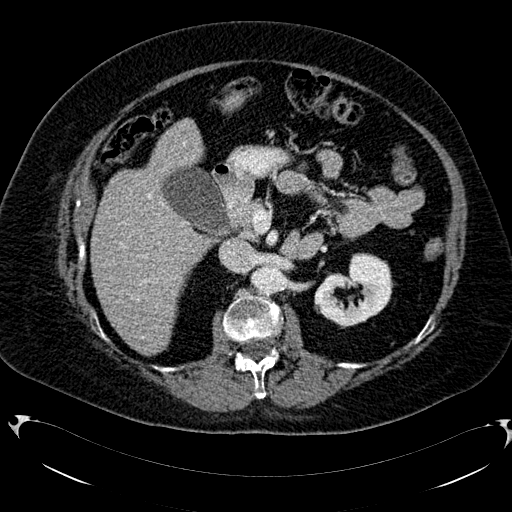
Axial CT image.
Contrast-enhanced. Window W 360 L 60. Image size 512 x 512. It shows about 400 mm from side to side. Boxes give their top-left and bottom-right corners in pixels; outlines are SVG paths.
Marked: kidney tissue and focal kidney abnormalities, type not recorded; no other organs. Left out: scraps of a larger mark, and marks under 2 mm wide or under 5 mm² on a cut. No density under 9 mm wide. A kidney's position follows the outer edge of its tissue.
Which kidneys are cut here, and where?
No right kidney on this image. Left kidney tissue: outline M356 255L374 256L377 259L383 261L388 266L390 275V298L387 306L379 314L370 317L364 323L343 326L335 323L334 321L328 319L327 317L321 314V307L316 303L314 304V299L317 289L329 275L340 274L346 276L347 278L349 277V271L351 270V262L353 256Z.
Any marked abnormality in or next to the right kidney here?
No.
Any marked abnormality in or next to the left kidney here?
Yes. Focal lesion of the left kidney, medial part, 7 x 5 mm, at x1=314 y1=302 x2=322 y2=313.